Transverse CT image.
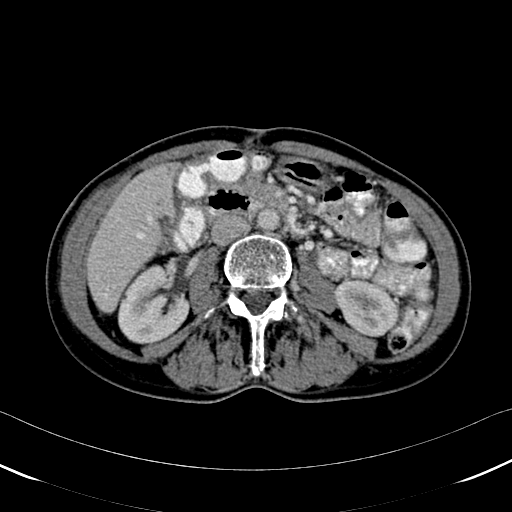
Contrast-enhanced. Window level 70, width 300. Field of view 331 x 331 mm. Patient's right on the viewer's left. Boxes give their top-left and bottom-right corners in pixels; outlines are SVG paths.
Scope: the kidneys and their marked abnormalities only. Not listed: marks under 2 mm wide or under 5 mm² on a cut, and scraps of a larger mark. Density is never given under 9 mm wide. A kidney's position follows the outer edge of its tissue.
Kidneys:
The right renal parenchyma is at x1=117 y1=264 x2=191 y2=345, at the level of its middle third. Left kidney x1=335 y1=278 x2=400 y2=339, cut through its lower third.
Right renal focal lesion, at x1=122 y1=294 x2=128 y2=300; under 5 mm on this cut.
No focal lesion is recorded in the left kidney on this cut.